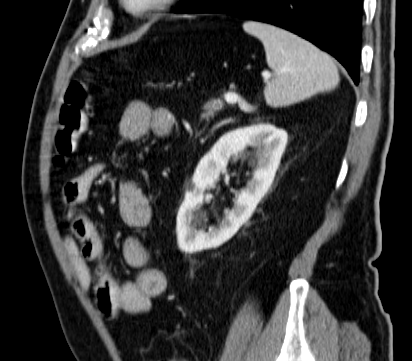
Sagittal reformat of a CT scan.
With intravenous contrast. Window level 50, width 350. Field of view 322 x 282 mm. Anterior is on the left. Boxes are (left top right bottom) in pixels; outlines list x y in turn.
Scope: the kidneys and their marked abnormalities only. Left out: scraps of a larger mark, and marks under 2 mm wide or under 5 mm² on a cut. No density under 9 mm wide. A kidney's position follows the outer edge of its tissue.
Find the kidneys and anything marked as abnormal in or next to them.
Left kidney tissue: (174 121 290 256).
The left kidney has a focal abnormality of 8 mm, anterior middle third, at (183 179 195 192).